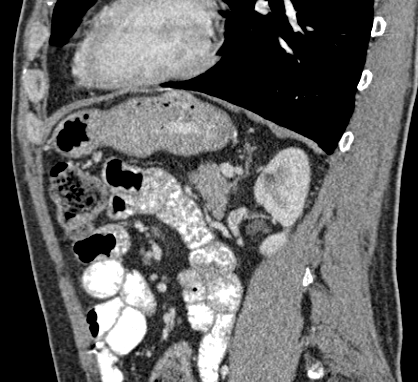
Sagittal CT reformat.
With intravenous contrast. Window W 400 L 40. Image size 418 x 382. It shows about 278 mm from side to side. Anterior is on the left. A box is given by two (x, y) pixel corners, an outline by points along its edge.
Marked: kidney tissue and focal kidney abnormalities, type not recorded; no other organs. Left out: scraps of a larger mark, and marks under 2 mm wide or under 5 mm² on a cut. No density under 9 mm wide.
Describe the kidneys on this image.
Left kidney tissue: outline (290, 147) (300, 148) (304, 151) (308, 156) (308, 160) (310, 162) (310, 183) (308, 186) (307, 199) (298, 220) (295, 225) (290, 229) (290, 231) (285, 235) (281, 244) (272, 251) (261, 252) (260, 249) (265, 239) (268, 236) (279, 235) (281, 233) (281, 229) (276, 220) (256, 201) (254, 195) (254, 187) (262, 170) (267, 164) (279, 152).
[{"finding": "lesion", "kidney": "left", "notes": "seen only at its margin on this cut", "location": "(266, 174)-(272, 182)"}]